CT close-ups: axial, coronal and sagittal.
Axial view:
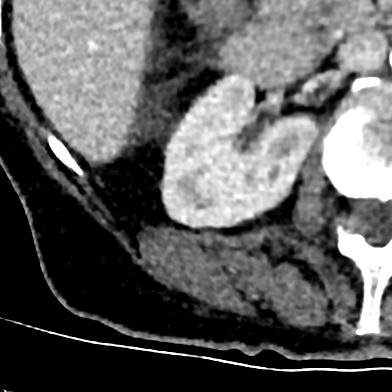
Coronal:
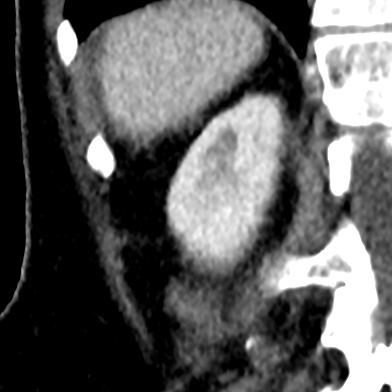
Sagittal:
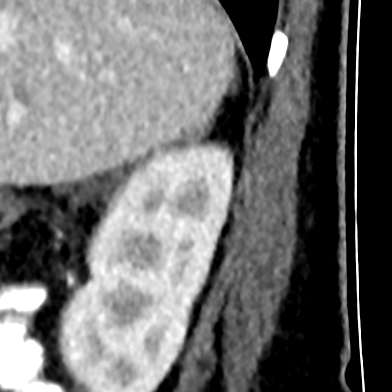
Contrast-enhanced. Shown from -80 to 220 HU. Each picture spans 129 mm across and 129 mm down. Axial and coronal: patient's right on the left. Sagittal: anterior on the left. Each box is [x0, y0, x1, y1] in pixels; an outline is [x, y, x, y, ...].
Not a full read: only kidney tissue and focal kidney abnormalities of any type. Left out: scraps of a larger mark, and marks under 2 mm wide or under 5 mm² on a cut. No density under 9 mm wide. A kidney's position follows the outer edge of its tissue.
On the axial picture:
Right kidney tissue: outline [228, 75, 243, 76, 248, 80, 253, 89, 248, 110, 238, 123, 238, 130, 236, 133, 236, 153, 238, 155, 252, 154, 256, 149, 260, 137, 275, 126, 281, 119, 287, 117, 310, 119, 315, 125, 315, 139, 303, 159, 302, 168, 296, 175, 292, 187, 280, 201, 263, 209, 248, 221, 237, 226, 188, 226, 169, 212, 164, 204, 165, 170, 168, 162, 169, 145, 173, 133, 184, 115, 193, 108, 206, 93, 219, 87, 220, 83, 224, 80, 223, 78].
The right kidney shows no marked focal lesion here.
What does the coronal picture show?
Right kidney tissue: outline [247, 97, 269, 101, 281, 109, 281, 148, 279, 151, 279, 163, 276, 177, 271, 182, 262, 199, 258, 224, 254, 231, 251, 244, 239, 253, 226, 254, 216, 261, 205, 261, 184, 244, 169, 212, 174, 189, 175, 174, 185, 157, 214, 119, 237, 108].
No focal lesion is recorded in the right kidney on this cut.
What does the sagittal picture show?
Right kidney tissue: outline [210, 147, 217, 147, 223, 150, 231, 159, 232, 175, 230, 180, 230, 197, 226, 208, 225, 219, 218, 229, 210, 256, 206, 280, 193, 303, 180, 348, 152, 391, 90, 391, 71, 368, 63, 351, 63, 330, 68, 313, 91, 275, 90, 259, 94, 240, 113, 203, 140, 173, 162, 158].
No focal lesion is recorded in the right kidney on this cut.